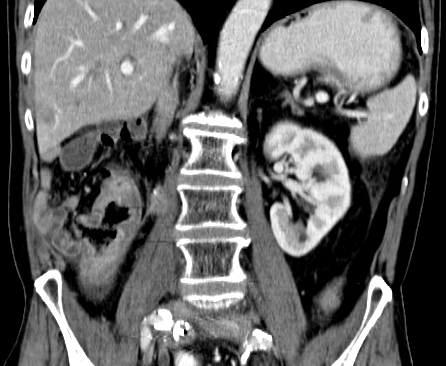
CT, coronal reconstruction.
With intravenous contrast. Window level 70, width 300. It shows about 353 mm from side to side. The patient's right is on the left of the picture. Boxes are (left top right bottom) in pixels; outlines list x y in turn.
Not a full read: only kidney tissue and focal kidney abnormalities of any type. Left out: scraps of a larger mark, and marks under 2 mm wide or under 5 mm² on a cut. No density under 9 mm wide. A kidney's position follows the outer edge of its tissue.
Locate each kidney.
The right renal fossa holds no kidney. Left kidney tissue: outline (279 123 293 123 304 128 312 129 321 133 331 140 337 147 345 161 351 184 351 204 345 215 313 250 299 258 290 256 279 244 271 226 270 210 272 205 274 204 278 203 290 205 293 212 291 219 293 224 295 226 302 226 304 228 307 225 310 211 313 208 315 203 310 195 312 189 297 177 296 173 298 171 298 169 292 162 289 155 286 154 279 160 272 161 267 157 265 153 266 137 272 128).
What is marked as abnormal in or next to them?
10 x 8 mm abnormality of the left kidney, lower pole, at (298 229 309 244).
Abnormality of the left kidney, mid portion, 11 x 10 mm, at (313 164 327 179); mean about 30 HU, hypodense to the adjacent parenchyma (150 HU).